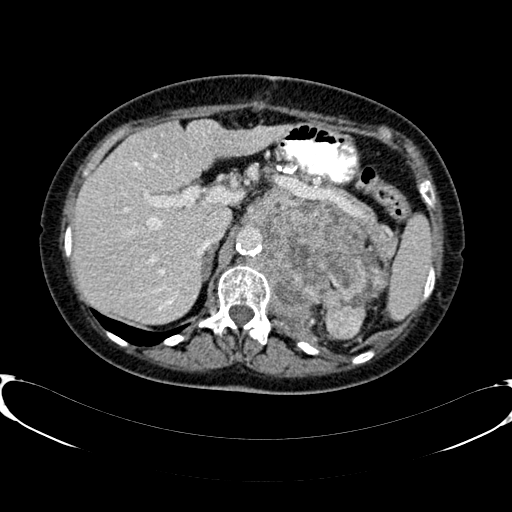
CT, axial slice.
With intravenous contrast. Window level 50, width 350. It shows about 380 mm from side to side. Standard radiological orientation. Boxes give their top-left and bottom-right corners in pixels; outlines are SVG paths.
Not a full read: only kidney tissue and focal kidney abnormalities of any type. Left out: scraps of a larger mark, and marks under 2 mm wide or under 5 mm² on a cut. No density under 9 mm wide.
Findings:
No kidney is on this slice, which lies about 3 cm above the level of the kidney.